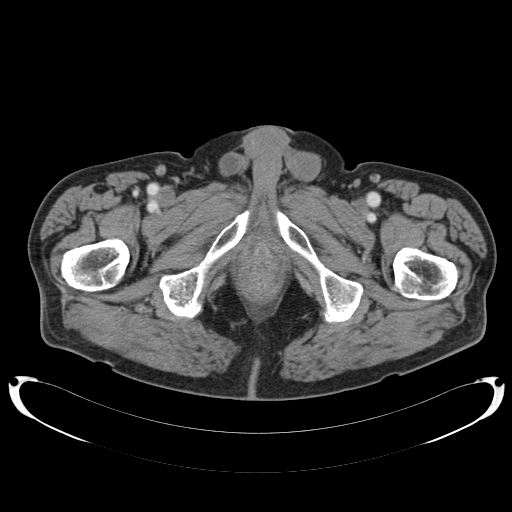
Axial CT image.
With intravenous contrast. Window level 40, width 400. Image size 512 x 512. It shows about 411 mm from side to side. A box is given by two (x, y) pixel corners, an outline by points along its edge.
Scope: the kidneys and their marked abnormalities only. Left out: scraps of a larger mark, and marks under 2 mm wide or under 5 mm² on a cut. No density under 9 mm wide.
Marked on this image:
The slice lies below the level of the kidneys, by about 20 cm; no kidney tissue is cut.